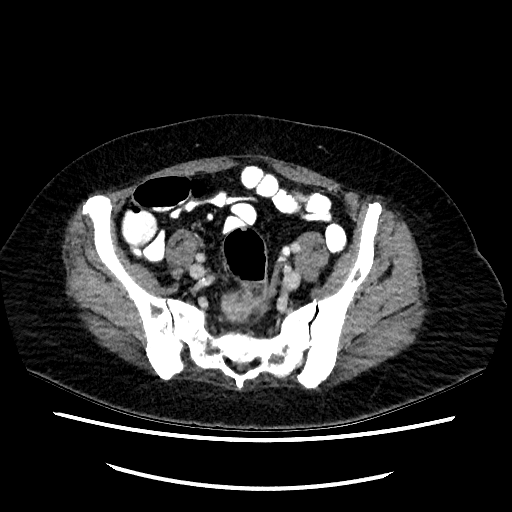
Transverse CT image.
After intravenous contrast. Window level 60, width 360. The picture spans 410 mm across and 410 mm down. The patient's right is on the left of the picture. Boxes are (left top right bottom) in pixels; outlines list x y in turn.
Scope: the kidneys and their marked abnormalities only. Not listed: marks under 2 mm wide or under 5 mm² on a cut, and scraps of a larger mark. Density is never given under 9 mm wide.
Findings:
This slice is about 5 cm below the level of the kidneys and shows no kidney.